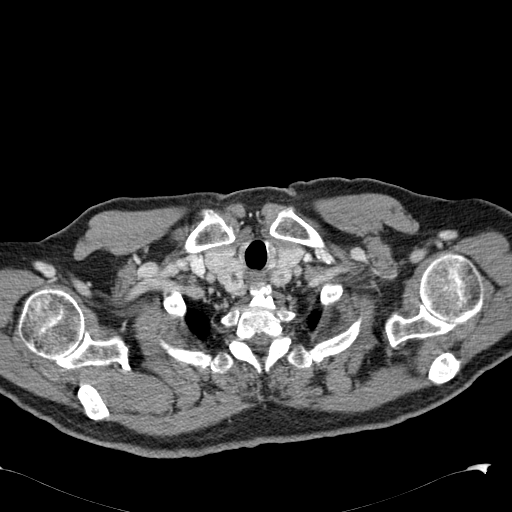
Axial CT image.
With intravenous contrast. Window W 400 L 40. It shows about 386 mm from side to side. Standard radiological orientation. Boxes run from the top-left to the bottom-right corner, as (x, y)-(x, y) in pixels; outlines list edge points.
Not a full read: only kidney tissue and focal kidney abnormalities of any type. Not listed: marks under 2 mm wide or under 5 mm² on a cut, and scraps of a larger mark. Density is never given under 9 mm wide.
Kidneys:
The slice lies above the level of the kidney, by roughly 30 cm; no kidney tissue is cut.